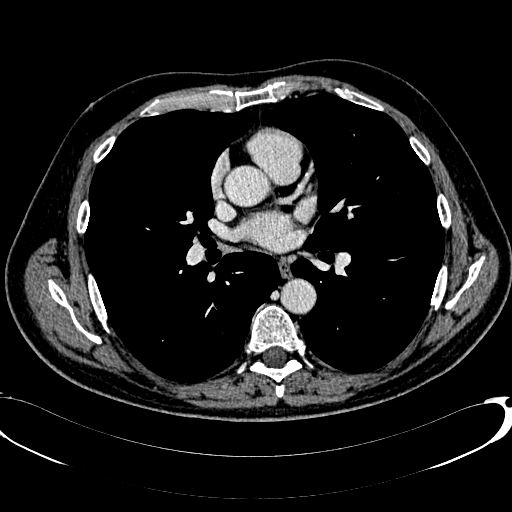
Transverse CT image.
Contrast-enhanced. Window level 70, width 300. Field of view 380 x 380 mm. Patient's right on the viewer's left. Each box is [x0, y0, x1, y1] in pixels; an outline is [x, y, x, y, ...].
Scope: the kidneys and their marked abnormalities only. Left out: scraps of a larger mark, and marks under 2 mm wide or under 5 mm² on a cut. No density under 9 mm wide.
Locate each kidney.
No kidney is on this slice, which lies roughly 11 cm above the level of the kidneys.
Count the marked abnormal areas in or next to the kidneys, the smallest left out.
None.